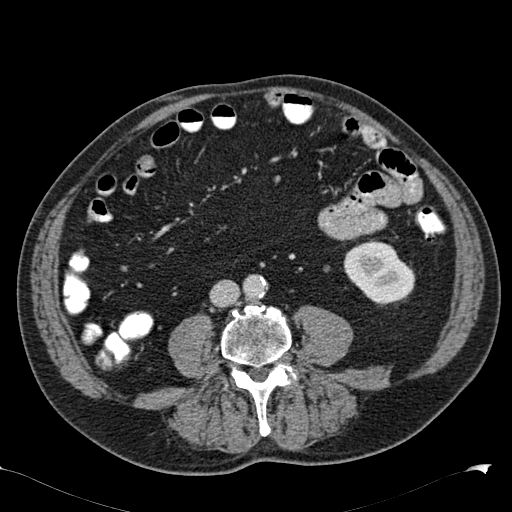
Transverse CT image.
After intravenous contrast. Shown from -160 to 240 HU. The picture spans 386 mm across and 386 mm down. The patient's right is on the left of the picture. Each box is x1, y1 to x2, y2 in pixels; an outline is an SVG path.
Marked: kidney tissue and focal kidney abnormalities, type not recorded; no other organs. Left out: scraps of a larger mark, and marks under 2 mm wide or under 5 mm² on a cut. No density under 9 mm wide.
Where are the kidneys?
The right kidney is not seen on this cut. Left kidney tissue: x1=343 y1=239 x2=417 y2=306; the slice crosses its lower pole.
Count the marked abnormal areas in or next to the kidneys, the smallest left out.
None.
No lesion is recorded in the left kidney on this cut.